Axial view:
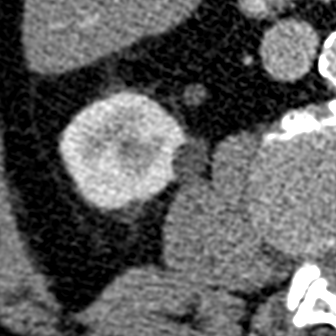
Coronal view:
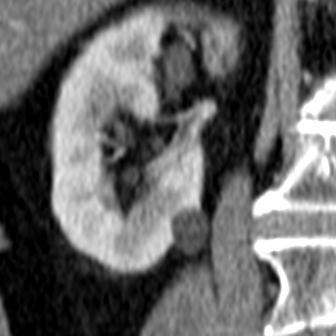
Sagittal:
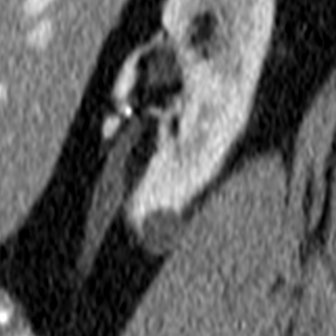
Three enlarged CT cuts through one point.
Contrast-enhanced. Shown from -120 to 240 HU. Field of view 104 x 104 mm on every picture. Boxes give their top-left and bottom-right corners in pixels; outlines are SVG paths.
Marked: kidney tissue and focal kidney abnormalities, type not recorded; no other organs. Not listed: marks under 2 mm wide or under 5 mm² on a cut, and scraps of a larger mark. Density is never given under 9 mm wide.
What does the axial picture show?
The right renal parenchyma is at x1=58 y1=90 x2=193 y2=209, at the level of its lower pole.
15 x 10 mm abnormality of the right kidney, medial part, at x1=173 y1=138 x2=210 y2=188; attenuation near 5 HU, close to water in density.
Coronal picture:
Right kidney tissue: in two parts, outline M140 12L157 13L166 23L152 61V89L157 111L152 117L121 113L101 126L102 150L107 172V180L104 183L110 188L111 194L108 198L116 209L125 215H128L144 199L150 188L158 186L161 183L169 156L187 147L195 148L203 154L204 181L199 200V209L180 213L175 222L174 242L161 258L155 264L139 271H117L102 264L87 252L72 244L54 214L52 192L56 169L52 161L54 151L53 133L55 130L58 101L69 81L68 72L84 56L89 38L103 28Z and x1=208 y1=16 x2=239 y2=64.
14 x 11 mm abnormality of the right kidney, medial lower pole, at x1=172 y1=208 x2=211 y2=256.
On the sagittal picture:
Right kidney tissue: outline M169 0H274L273 27L258 82L250 98L245 126L230 154L219 165L213 176L194 194L182 216L172 211H151L148 213V219L142 229L137 230L134 224L133 203L141 189L142 180L149 169V164L156 159L163 144L178 134L180 124L190 106L197 88L190 78L192 72L191 62L188 59L181 58L171 35L163 23V13L166 3Z (cut off by the picture's edge).
15 x 14 mm abnormality of the right kidney, lower pole, at x1=138 y1=208 x2=190 y2=257.
The abnormality at x1=173 y1=138 x2=210 y2=188 (axial), x1=172 y1=208 x2=211 y2=256 (coronal) and x1=138 y1=208 x2=190 y2=257 (sagittal) is one and the same: right kidney, medial lower pole, 11 mm wide, 15 mm deep and 14 mm tall on these cuts.